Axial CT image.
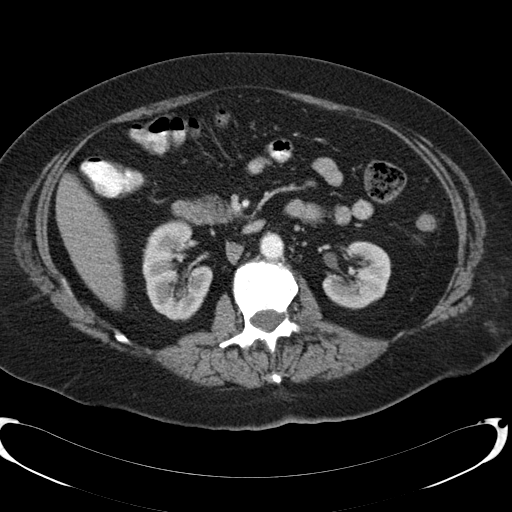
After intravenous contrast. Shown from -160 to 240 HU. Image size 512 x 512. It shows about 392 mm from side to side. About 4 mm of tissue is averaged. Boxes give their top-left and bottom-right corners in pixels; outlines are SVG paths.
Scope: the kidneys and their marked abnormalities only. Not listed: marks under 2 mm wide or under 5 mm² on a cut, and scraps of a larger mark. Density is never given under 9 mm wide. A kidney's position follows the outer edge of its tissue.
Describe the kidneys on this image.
Right kidney tissue: x1=141 y1=220 x2=214 y2=323. Left kidney x1=321 y1=239 x2=392 y2=310, cut through its mid portion.
No focal lesion is recorded in either kidney on this cut.